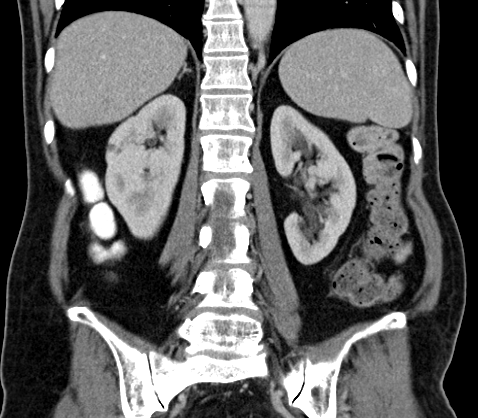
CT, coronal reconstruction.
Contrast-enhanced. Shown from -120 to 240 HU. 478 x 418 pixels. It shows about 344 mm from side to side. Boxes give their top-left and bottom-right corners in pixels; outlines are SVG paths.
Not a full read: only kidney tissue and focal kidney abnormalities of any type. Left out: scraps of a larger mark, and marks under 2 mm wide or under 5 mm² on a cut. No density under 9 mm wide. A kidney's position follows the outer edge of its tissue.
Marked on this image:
Right kidney tissue: x1=103 y1=92 x2=188 y2=241. Left kidney tissue: x1=268 y1=104 x2=358 y2=267.
The right kidney has an abnormality of 10 mm, lateral part, at x1=106 y1=143 x2=122 y2=154.